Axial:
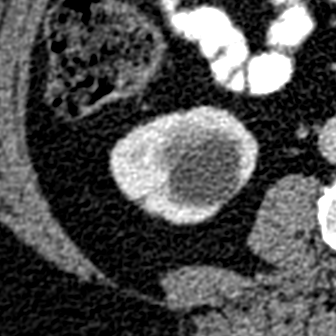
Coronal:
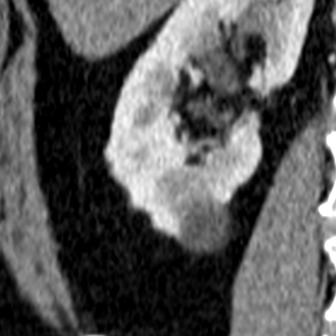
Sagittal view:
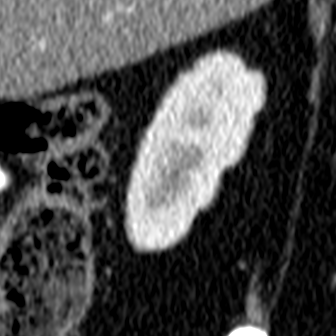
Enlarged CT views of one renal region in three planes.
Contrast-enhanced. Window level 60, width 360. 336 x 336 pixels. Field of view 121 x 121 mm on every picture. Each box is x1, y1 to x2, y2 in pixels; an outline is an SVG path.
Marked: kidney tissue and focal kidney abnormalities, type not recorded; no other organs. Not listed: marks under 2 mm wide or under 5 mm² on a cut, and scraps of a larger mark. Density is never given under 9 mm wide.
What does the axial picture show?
Right kidney tissue: outline M192 107H213L226 112L229 116L235 119L250 134V136L254 138L257 144V161L254 169L242 186L239 184L243 172V154L234 138H229L219 133H211L206 140L196 145H191L187 149L184 157L168 175V197L176 205L182 208L218 209L199 222L185 225L175 220H168L156 215H151L146 210V201L148 199L147 194L140 196L136 200L130 198L117 181V178L112 171V158L114 156L115 148L137 128H142L152 121L162 119L168 114H175L179 111H188Z, at the level of its lower pole.
[{"finding": "focal abnormality", "kidney": "right", "site": "posterolateral part", "size": "6 x 4 mm", "location": "x1=133 y1=192 x2=150 y2=210"},
{"finding": "focal abnormality", "kidney": "right", "site": "medial part", "size": "32 x 24 mm", "density": "about 10 HU inside, hypodense to the adjacent parenchyma (160 HU)", "location": "x1=166 y1=131 x2=245 y2=210"}]
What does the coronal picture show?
Right kidney tissue: outline M184 0H313V7L310 23L305 29L303 43L298 56V64L290 80L276 89H268L264 83L262 65L264 58V39L262 35L260 33L248 32L239 24L224 26L219 48L205 57L192 58L189 65L181 74L179 81L170 95V109L176 122V134L180 138L186 139L188 143L191 161L194 164H197L211 149L219 145L236 126L250 116L256 117L259 157L255 168L232 197L227 206H221L210 199H199L186 206L174 209L182 226V237L178 239L164 228L155 224L148 218L144 208L136 206L131 201L124 189V186L112 172L108 149L112 138V126L114 123L117 103L134 66L145 54L156 35L163 30L169 18Z (partly outside the picture).
[{"finding": "focal abnormality", "kidney": "right", "notes": "under 5 mm on this cut", "location": "x1=133 y1=205 x2=148 y2=214"},
{"finding": "focal abnormality", "kidney": "right", "site": "lower pole", "size": "23 x 20 mm", "location": "x1=171 y1=196 x2=232 y2=254"}]
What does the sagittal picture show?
Right kidney x1=125 y1=53 x2=265 y2=252.